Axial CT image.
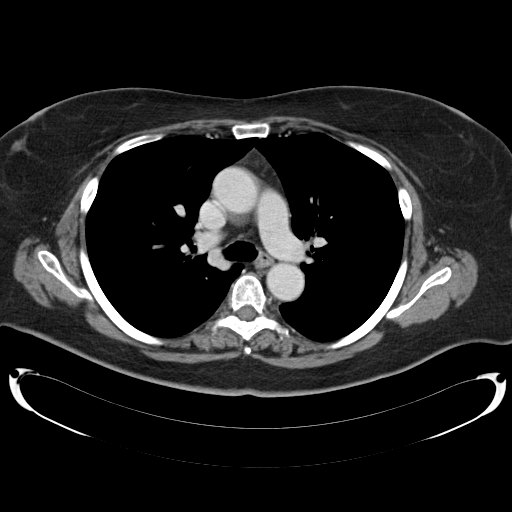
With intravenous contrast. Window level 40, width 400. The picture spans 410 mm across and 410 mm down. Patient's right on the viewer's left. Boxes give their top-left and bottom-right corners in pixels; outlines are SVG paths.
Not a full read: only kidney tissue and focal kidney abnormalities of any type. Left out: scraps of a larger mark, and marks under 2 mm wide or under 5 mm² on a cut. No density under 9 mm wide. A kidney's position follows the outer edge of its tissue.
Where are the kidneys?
No kidney is on this slice, which lies roughly 22 cm above the level of the kidney.
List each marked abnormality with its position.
None.